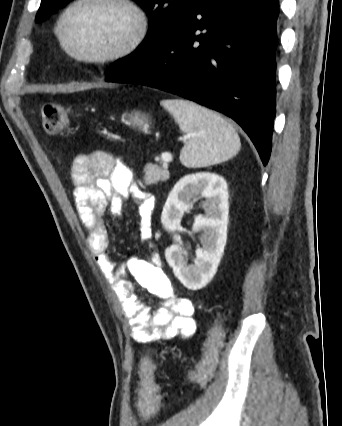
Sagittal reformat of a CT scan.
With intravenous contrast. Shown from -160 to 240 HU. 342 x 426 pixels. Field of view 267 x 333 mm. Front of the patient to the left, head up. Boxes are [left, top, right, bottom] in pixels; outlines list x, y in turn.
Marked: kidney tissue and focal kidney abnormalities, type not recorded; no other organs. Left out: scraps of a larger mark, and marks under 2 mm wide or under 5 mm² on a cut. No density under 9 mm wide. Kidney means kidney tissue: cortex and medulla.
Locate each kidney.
Left kidney tissue: outline [199, 172, 218, 173, 227, 180, 229, 191, 230, 222, 228, 226, 228, 237, 224, 249, 223, 258, 212, 277, 211, 283, 199, 290, 190, 290, 185, 288, 178, 281, 167, 262, 165, 249, 167, 246, 172, 244, 179, 245, 183, 250, 186, 259, 189, 262, 193, 261, 197, 251, 202, 247, 201, 243, 205, 237, 205, 236, 200, 231, 194, 232, 192, 230, 197, 216, 206, 212, 204, 201, 201, 198, 198, 198, 192, 202, 193, 207, 184, 214, 182, 220, 183, 230, 178, 232, 168, 232, 163, 227, 161, 223, 161, 214, 166, 199, 177, 180, 183, 176].
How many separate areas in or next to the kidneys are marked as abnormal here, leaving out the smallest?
None.
No focal abnormality is marked in the left kidney on this image.